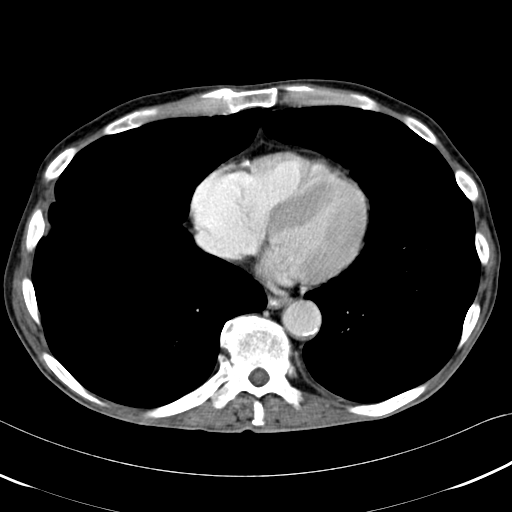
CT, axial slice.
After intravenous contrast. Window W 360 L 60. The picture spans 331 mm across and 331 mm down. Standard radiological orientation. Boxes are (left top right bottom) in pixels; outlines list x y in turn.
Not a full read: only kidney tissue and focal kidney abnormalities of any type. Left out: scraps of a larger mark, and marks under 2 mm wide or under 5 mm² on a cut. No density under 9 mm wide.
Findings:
The slice lies above the level of the kidneys, by about 5 cm; no kidney tissue is cut.